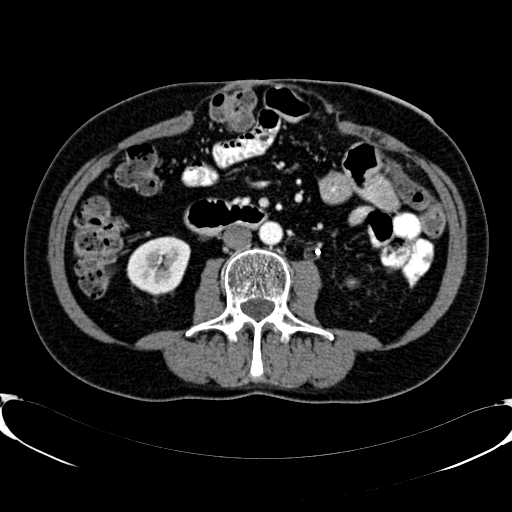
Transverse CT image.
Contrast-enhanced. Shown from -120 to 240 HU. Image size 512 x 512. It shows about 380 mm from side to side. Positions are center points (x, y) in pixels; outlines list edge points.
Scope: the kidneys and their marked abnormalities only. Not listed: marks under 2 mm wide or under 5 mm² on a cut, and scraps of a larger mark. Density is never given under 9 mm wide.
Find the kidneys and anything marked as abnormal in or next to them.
Right kidney tissue: outline (162, 237) (178, 238) (179, 240) (189, 245) (190, 259) (189, 263) (186, 266) (185, 274) (183, 275) (181, 282) (178, 286) (174, 290) (171, 292) (167, 292) (166, 294) (154, 295) (145, 290) (141, 290) (132, 283) (128, 275) (128, 264) (129, 259) (131, 258) (137, 248) (139, 248) (141, 245) (146, 244) (148, 241), at the level of its lower third. The left renal parenchyma is at center (352, 281).
No focal abnormality is marked in either kidney on this image.